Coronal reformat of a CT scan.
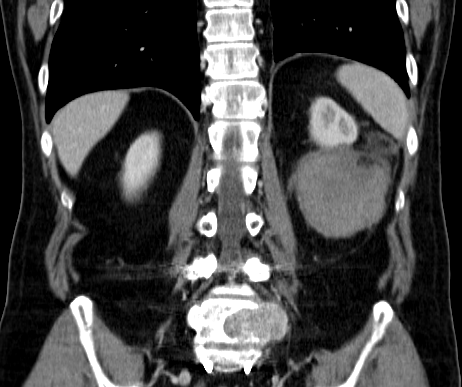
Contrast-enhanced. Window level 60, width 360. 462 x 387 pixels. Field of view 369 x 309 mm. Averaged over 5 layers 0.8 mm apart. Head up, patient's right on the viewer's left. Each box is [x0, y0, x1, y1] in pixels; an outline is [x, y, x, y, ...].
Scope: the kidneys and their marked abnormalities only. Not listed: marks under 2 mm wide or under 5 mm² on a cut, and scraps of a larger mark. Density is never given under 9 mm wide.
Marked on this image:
Right kidney [121, 131, 162, 199]. Left kidney tissue: in two parts, outline [320, 96, 329, 97, 334, 100, 341, 107, 343, 107, 353, 118, 358, 130, 358, 135, 352, 145, 339, 145, 336, 147, 319, 148, 310, 139, 310, 110, 316, 98] and outline [370, 141, 393, 141, 397, 146, 397, 149, 396, 150, 392, 149, 366, 150].
- The left kidney has an abnormality of 90 x 76 mm, outline [338, 145, 351, 145, 352, 148, 357, 150, 379, 150, 382, 148, 390, 148, 394, 149, 396, 153, 388, 162, 389, 176, 386, 184, 387, 187, 384, 189, 385, 200, 381, 218, 368, 227, 363, 229, 357, 229, 347, 236, 332, 237, 323, 234, 305, 219, 302, 209, 298, 204, 299, 201, 296, 195, 296, 182, 294, 174, 309, 153, 319, 148, 332, 147].
- The left kidney has an abnormality of 15 x 7 mm, at [370, 132, 391, 142].
The right kidney shows no marked abnormality here.